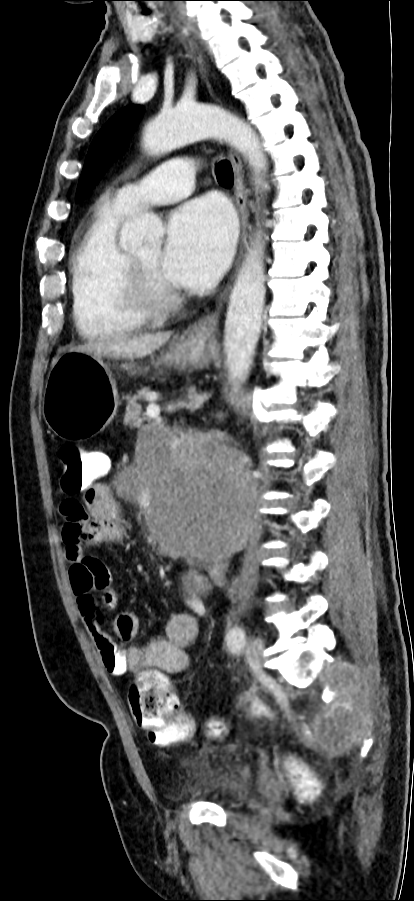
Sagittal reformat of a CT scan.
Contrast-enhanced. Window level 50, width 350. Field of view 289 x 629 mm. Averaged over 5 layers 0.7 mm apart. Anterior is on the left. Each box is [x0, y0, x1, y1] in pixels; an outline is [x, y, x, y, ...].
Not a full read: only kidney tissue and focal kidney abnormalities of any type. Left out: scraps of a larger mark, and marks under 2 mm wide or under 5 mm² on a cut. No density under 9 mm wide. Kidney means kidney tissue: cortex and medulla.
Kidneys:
No left kidney tissue is outlined on this cut, only the lesion.
[{"finding": "lesion", "kidney": "left", "size": "122 x 95 mm", "density": "average density 60 HU", "location": "outline [151, 425, 164, 427, 169, 430, 200, 431, 206, 433, 219, 432, 225, 435, 222, 440, 227, 448, 238, 449, 249, 456, 248, 460, 251, 463, 249, 468, 257, 481, 259, 491, 258, 494, 261, 501, 262, 531, 235, 553, 230, 558, 230, 560, 225, 560, 213, 565, 203, 567, 198, 571, 198, 572, 202, 575, 204, 583, 207, 588, 202, 593, 191, 594, 183, 589, 181, 577, 188, 572, 190, 566, 178, 559, 171, 558, 159, 551, 158, 547, 154, 543, 147, 531, 145, 521, 141, 512, 135, 506, 121, 499, 121, 492, 114, 483, 114, 479, 118, 472, 129, 467, 132, 464, 140, 430, 143, 427]"}]